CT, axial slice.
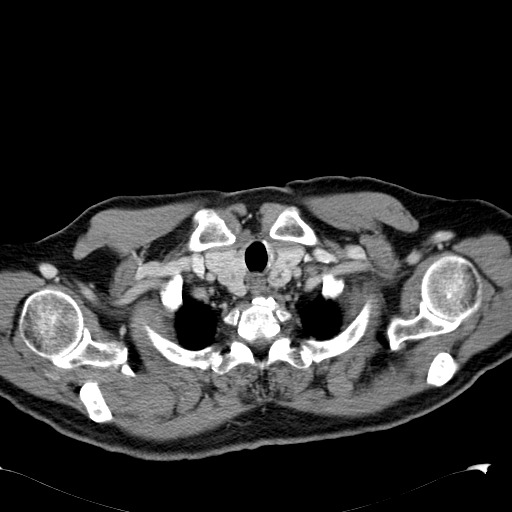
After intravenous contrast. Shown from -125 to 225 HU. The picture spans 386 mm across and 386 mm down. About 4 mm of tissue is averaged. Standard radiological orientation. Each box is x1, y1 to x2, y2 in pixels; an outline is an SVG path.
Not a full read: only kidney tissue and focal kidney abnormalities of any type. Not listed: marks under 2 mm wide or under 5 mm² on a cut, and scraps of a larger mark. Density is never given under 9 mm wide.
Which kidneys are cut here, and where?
The slice lies above the level of the kidney, by about 30 cm; no kidney tissue is cut.
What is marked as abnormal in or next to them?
None.